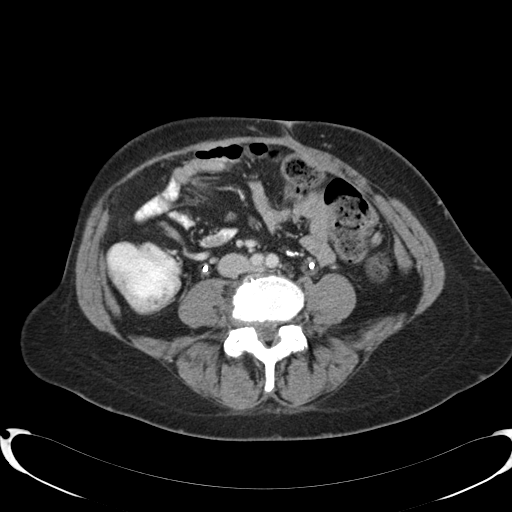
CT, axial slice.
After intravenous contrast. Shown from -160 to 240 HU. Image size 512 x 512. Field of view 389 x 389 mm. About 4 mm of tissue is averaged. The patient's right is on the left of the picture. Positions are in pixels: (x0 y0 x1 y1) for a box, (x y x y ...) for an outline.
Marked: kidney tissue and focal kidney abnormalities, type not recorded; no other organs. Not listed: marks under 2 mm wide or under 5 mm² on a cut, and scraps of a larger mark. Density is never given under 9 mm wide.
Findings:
No kidney is on this slice, which lies roughly 3 cm below the level of the kidneys.